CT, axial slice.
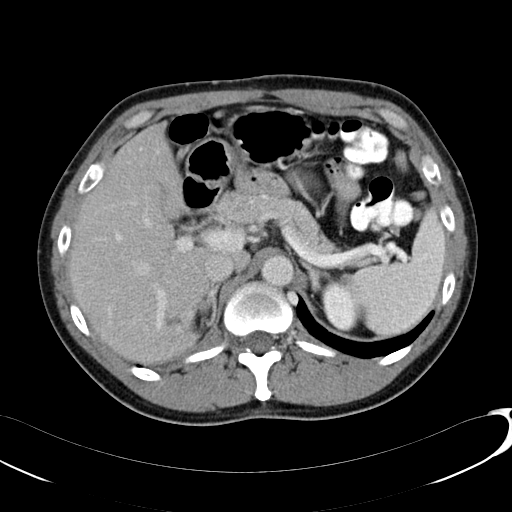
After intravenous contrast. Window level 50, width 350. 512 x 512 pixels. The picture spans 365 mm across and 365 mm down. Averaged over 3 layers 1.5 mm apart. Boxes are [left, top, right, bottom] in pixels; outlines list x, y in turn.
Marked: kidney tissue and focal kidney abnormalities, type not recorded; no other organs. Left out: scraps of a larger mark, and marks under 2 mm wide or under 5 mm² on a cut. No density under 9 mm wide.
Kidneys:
The right renal parenchyma is at [177, 307, 197, 326]. The left renal parenchyma is at [321, 281, 361, 333]; the slice crosses its upper pole.
No focal abnormality is marked in either kidney on this image.